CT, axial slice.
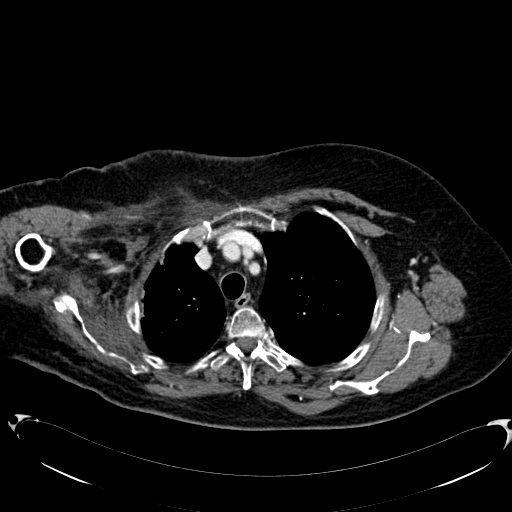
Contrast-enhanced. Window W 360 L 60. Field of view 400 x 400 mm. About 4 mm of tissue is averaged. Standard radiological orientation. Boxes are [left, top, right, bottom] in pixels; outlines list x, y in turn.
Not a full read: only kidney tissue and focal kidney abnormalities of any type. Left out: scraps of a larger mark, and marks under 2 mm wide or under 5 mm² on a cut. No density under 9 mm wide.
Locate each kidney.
This slice is roughly 21 cm above the level of the kidneys and shows no kidney.
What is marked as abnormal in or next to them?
None.